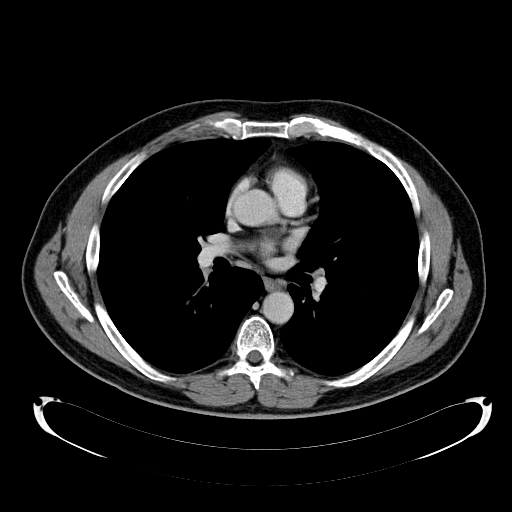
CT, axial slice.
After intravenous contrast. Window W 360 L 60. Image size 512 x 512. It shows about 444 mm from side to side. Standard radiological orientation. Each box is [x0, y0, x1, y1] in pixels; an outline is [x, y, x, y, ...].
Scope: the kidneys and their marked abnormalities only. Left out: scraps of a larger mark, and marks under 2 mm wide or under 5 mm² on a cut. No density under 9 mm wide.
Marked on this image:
This slice is about 16 cm above the level of the kidneys and shows no kidney.